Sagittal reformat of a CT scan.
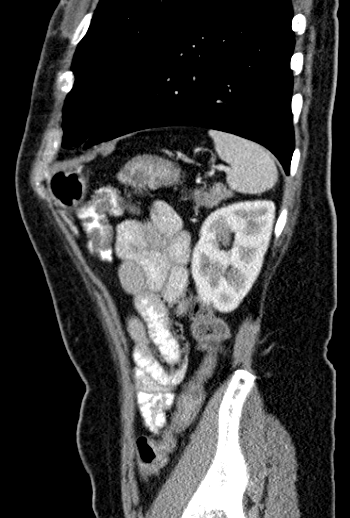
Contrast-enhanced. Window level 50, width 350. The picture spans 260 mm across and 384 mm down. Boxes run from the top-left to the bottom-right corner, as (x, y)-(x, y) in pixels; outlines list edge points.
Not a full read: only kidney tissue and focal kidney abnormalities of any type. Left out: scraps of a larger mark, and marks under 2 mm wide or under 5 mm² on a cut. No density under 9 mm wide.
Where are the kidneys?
Left kidney tissue: (190, 199)-(277, 314).
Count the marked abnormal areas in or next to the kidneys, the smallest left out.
None.
The left kidney shows no marked lesion here.